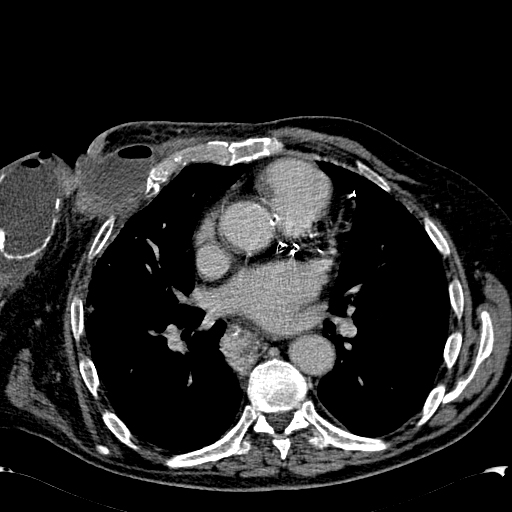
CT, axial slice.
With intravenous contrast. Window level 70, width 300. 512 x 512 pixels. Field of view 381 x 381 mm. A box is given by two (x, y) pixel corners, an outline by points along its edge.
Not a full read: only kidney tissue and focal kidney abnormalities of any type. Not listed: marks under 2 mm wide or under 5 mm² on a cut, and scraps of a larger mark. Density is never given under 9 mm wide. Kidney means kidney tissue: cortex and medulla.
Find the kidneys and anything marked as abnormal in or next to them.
This slice is roughly 13 cm above the level of the kidneys and shows no kidney.